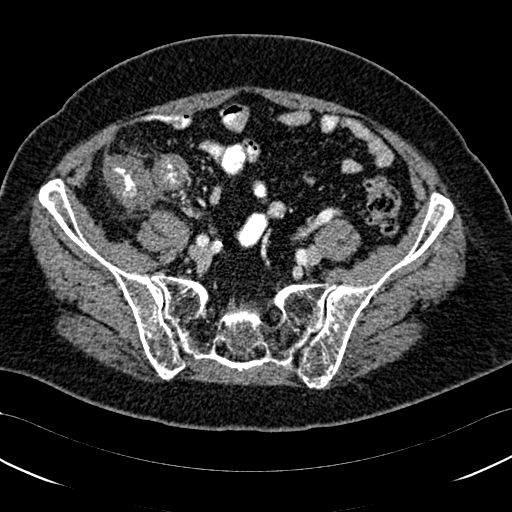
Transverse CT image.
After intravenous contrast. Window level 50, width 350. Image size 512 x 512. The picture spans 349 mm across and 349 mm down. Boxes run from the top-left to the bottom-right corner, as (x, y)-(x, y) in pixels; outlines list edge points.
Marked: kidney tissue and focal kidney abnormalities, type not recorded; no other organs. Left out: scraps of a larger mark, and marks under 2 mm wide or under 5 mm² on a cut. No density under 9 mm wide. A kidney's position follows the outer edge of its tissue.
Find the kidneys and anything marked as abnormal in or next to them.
This slice is about 7 cm below the level of the kidneys and shows no kidney.